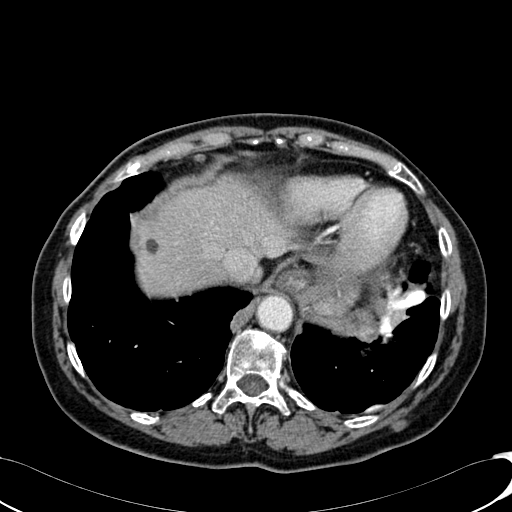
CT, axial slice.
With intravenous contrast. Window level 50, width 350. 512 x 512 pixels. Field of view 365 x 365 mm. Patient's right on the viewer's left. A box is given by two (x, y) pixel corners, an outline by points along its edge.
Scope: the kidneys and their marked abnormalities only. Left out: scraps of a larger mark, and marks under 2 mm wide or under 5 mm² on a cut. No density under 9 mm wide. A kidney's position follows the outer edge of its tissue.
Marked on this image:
This slice is about 3 cm above the level of the kidneys and shows no kidney.